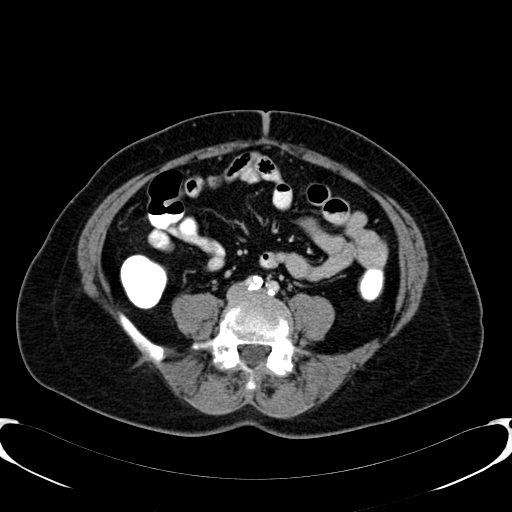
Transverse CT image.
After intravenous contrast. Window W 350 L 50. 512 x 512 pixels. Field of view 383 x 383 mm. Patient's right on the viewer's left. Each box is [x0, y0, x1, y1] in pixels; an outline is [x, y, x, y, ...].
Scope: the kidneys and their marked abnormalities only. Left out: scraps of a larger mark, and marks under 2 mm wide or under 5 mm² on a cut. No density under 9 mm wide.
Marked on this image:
This slice is less than 3 cm below the level of the kidneys and shows no kidney.